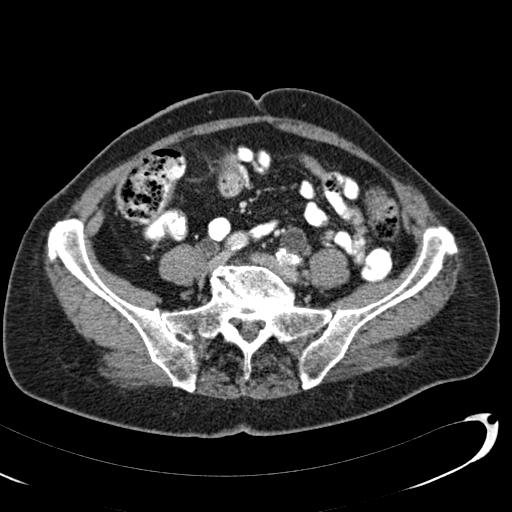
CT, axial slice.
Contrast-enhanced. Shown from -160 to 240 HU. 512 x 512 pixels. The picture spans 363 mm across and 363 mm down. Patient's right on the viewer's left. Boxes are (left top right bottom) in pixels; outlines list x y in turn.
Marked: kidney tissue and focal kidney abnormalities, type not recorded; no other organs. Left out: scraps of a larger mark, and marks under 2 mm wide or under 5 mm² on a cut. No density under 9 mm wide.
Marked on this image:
The slice lies below the level of the kidneys, by about 3 cm; no kidney tissue is cut.